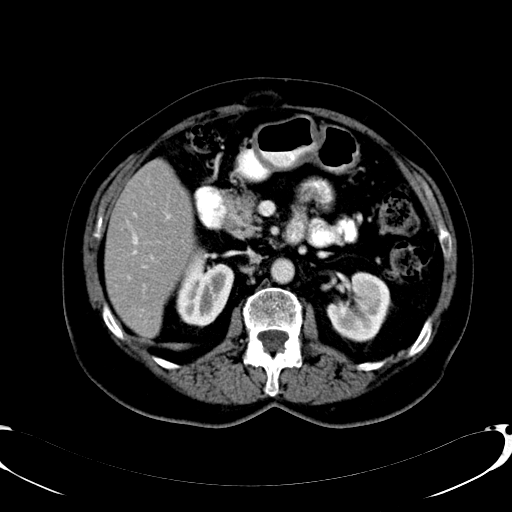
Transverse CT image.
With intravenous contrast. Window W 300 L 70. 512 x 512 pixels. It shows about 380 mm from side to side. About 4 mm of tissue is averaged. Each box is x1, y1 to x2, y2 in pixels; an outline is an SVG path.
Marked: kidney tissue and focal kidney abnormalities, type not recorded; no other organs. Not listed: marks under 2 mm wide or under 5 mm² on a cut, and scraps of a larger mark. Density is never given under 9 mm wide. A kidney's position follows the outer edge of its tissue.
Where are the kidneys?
The right renal parenchyma is at x1=175 y1=253 x2=236 y2=328; the slice crosses its upper pole. Left kidney x1=324 y1=270 x2=391 y2=343; the slice crosses its interpolar region.
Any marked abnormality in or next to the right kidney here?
No. The right kidney shows no marked abnormality here.
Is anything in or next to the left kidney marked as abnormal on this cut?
Yes. Left renal abnormality, at x1=350 y1=305 x2=356 y2=312; seen only at its margin on this cut.